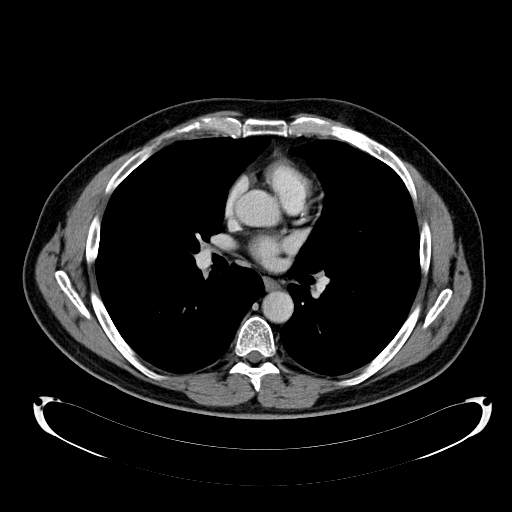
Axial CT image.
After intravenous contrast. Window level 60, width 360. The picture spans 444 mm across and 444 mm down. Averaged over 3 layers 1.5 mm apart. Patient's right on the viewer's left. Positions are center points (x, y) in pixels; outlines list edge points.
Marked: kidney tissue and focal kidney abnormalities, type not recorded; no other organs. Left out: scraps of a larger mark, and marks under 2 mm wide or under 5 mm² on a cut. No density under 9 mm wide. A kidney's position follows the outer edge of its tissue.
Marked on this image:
No kidney is on this slice, which lies about 15 cm above the level of the kidneys.